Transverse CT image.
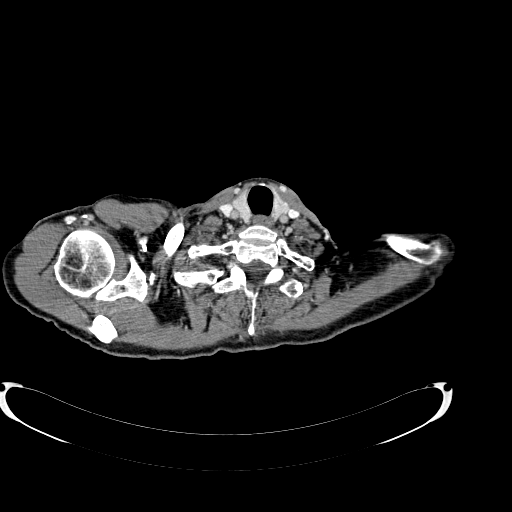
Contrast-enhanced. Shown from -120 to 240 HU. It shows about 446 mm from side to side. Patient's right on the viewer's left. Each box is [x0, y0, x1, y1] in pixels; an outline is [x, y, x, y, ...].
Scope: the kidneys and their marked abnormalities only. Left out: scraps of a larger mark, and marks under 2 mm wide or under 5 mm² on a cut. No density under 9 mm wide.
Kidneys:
The slice lies above the level of the kidneys, by about 30 cm; no kidney tissue is cut.